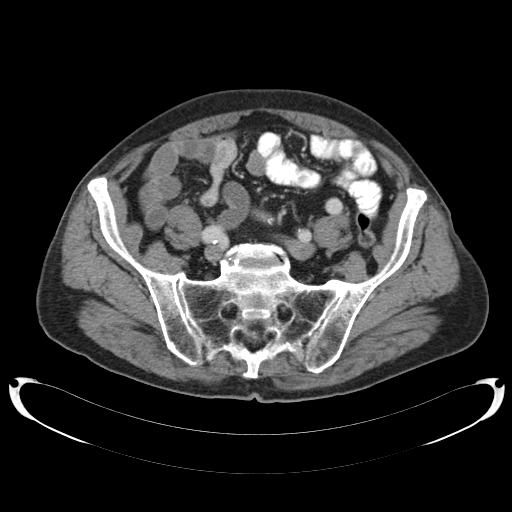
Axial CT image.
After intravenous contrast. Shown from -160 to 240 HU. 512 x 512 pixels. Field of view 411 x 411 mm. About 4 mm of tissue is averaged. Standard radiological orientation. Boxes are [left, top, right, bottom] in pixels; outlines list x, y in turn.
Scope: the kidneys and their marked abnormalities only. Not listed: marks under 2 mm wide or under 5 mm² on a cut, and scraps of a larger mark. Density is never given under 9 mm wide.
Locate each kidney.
This slice is about 6 cm below the level of the kidneys and shows no kidney.
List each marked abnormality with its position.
None.